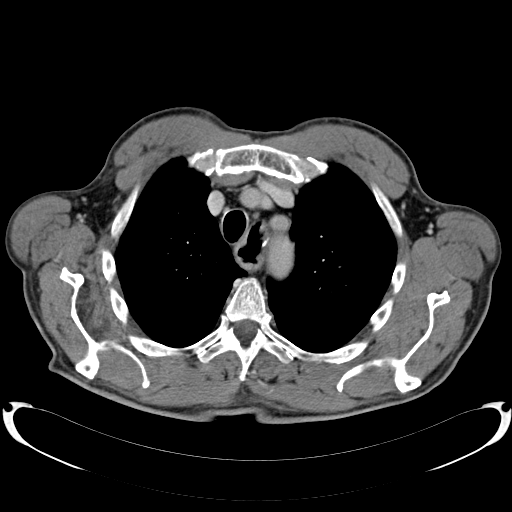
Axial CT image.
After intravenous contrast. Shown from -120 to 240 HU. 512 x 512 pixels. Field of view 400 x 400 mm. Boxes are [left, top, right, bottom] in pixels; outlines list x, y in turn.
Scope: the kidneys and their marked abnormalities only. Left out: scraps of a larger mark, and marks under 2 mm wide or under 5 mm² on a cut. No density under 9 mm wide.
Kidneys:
No kidney is on this slice, which lies about 16 cm above the level of the kidneys.